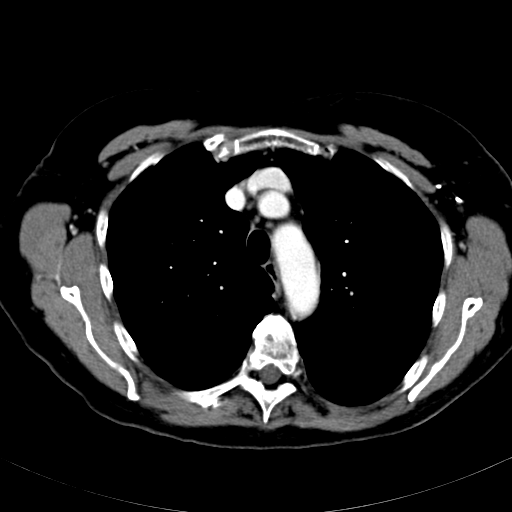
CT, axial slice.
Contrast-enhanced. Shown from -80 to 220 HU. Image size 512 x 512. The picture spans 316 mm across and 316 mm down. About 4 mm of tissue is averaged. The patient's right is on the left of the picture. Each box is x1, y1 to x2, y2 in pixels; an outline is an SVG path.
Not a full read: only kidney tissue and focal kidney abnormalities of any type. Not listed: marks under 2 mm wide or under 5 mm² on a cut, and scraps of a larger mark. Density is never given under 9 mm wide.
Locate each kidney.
This slice is roughly 13 cm above the level of the kidneys and shows no kidney.
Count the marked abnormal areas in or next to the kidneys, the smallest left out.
None.